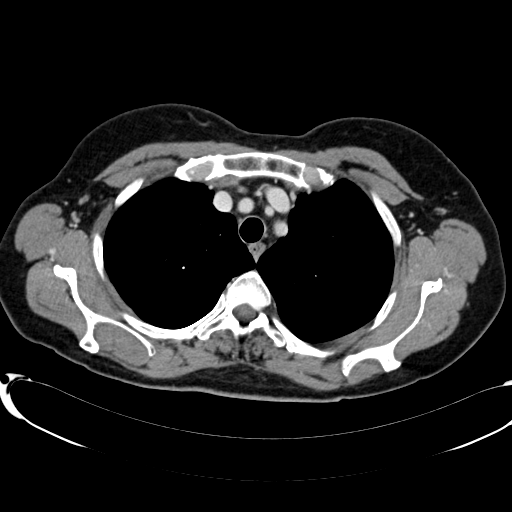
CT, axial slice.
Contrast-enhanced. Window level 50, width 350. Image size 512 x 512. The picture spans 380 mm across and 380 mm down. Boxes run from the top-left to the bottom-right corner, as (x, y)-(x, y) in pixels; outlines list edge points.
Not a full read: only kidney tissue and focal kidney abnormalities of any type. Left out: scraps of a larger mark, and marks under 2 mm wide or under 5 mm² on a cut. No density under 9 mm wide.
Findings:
This slice is about 24 cm above the level of the kidneys and shows no kidney.